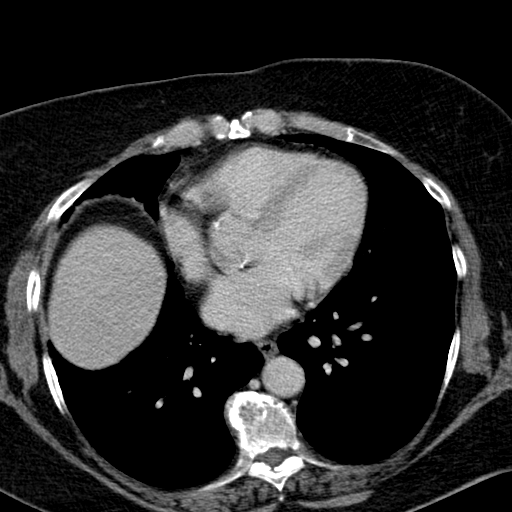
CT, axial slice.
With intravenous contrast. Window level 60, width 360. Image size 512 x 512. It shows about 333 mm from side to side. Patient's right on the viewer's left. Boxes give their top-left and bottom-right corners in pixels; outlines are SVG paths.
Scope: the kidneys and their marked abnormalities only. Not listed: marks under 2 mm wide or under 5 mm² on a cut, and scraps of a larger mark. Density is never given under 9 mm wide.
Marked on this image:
The slice lies above the level of the kidneys, by roughly 10 cm; no kidney tissue is cut.